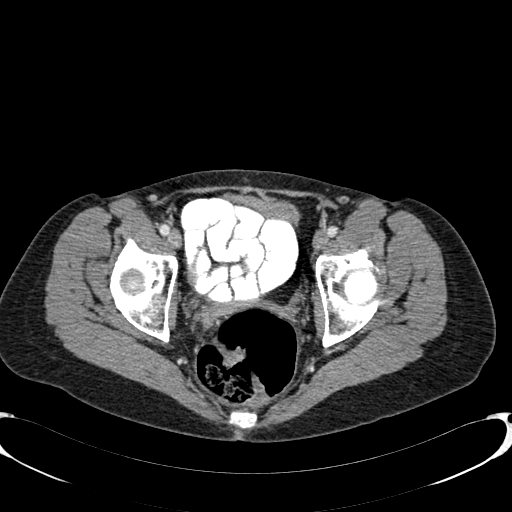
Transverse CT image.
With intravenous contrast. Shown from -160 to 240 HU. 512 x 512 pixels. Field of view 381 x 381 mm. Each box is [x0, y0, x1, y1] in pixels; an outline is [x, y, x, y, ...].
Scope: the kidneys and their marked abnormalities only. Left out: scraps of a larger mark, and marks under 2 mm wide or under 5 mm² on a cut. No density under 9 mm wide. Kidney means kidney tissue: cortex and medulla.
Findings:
No kidney is on this slice, which lies roughly 16 cm below the level of the kidneys.